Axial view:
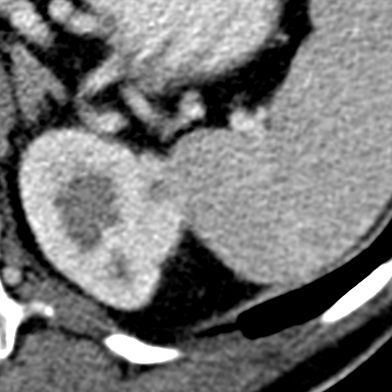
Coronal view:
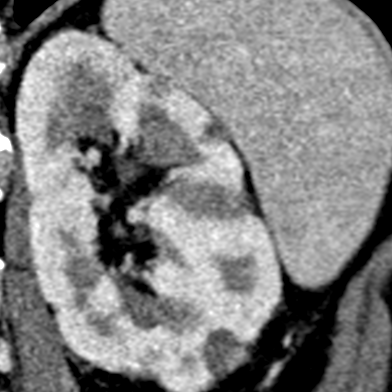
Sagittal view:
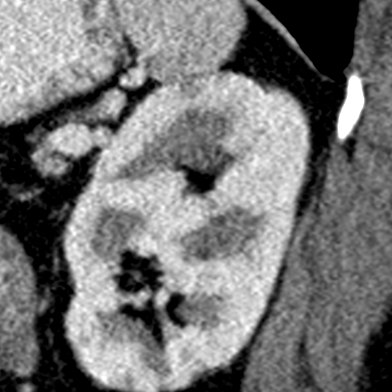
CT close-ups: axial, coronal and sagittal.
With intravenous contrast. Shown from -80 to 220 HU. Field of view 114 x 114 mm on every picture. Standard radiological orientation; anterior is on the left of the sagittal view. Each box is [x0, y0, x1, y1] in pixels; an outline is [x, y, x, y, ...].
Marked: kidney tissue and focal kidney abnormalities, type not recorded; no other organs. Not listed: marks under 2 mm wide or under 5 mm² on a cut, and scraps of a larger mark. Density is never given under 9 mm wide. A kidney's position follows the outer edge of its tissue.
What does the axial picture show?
Left kidney [16, 126, 187, 313], cut through its upper pole.
6 by 5 mm abnormality of the left kidney, lateral part, at [150, 177, 173, 203].
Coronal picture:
Left kidney tissue: outline [63, 28, 92, 32, 118, 48, 133, 65, 152, 78, 152, 88, 157, 95, 163, 95, 174, 86, 178, 86, 203, 107, 207, 121, 204, 133, 205, 137, 212, 142, 226, 142, 232, 146, 238, 156, 244, 175, 244, 187, 249, 207, 252, 213, 263, 222, 267, 235, 272, 241, 273, 249, 280, 264, 280, 274, 283, 282, 283, 294, 276, 310, 246, 355, 236, 363, 231, 360, 235, 355, 238, 341, 231, 333, 226, 330, 220, 330, 208, 337, 203, 348, 202, 358, 218, 375, 211, 385, 196, 391, 175, 391, 154, 378, 122, 374, 88, 365, 65, 340, 55, 310, 43, 292, 32, 251, 32, 204, 20, 153, 18, 100, 21, 83, 26, 77, 31, 60, 45, 41].
6 by 5 mm abnormality of the left kidney, lateral upper pole, at [150, 77, 175, 99]. The left kidney has an abnormality of 12 by 10 mm, lateral lower pole, at [200, 328, 240, 374]. 6 by 5 mm abnormality of the left kidney, lateral part, at [202, 121, 225, 145].
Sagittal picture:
The left renal parenchyma is at [61, 69, 313, 391].
Abnormality of the left kidney, upper pole, 7 by 5 mm, at [177, 77, 204, 98].
The abnormality at [150, 177, 173, 203] (axial), [150, 77, 175, 99] (coronal) and [177, 77, 204, 98] (sagittal) is one and the same: left kidney, lateral upper pole, 6 mm wide, 7 mm deep and 5 mm tall on these cuts.